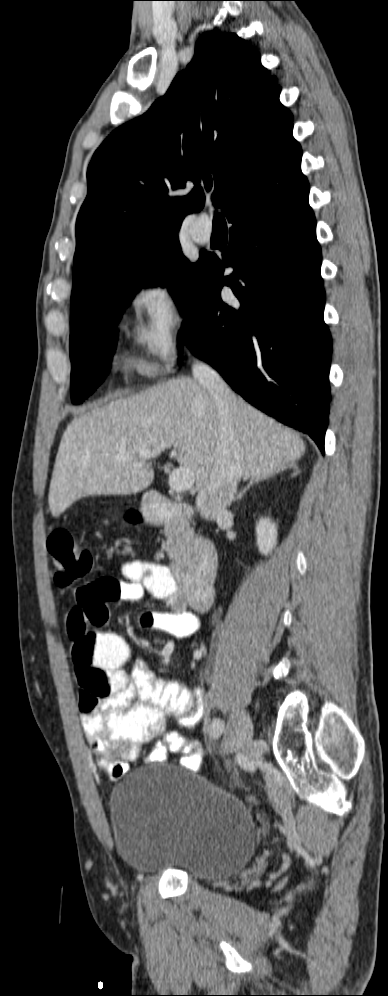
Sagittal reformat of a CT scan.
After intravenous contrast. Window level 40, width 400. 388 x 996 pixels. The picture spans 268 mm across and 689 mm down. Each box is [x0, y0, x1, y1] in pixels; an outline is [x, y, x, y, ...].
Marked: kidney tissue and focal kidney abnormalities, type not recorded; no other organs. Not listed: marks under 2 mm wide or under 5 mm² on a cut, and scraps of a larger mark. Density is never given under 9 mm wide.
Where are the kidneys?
Right kidney [255, 517, 279, 555].
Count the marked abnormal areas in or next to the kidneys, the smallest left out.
None.
No focal lesion is recorded in the right kidney on this cut.